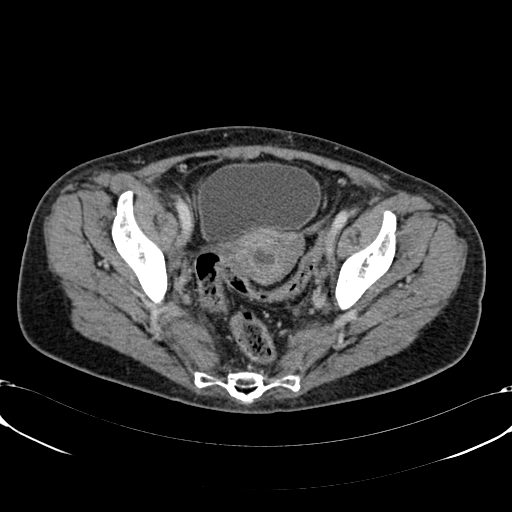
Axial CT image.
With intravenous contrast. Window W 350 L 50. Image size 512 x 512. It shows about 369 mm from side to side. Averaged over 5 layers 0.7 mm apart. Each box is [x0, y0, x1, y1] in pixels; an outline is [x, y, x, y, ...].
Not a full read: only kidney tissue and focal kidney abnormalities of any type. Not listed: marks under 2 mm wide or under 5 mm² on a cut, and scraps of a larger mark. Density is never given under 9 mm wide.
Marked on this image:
This slice is about 12 cm below the level of the kidneys and shows no kidney.